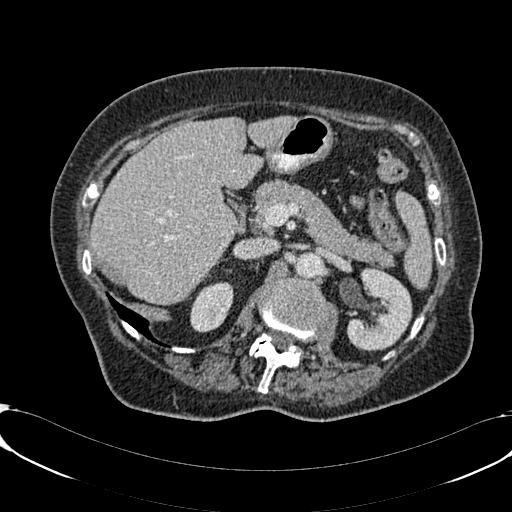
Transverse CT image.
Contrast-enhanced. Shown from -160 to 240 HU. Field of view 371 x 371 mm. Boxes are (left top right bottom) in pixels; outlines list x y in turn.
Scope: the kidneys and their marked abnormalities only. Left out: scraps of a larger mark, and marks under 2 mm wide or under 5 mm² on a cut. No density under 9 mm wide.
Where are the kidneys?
Right kidney tissue: outline (223 282 229 284 233 292 233 301 227 312 225 319 221 325 212 331 200 332 195 330 192 326 190 319 190 309 193 302 204 287), at the level of its upper pole. Left kidney tissue: outline (367 268 386 273 396 279 410 292 412 301 413 316 411 323 405 333 393 346 379 351 364 351 353 345 348 337 348 325 352 319 360 320 366 326 371 329 373 329 377 325 379 313 387 313 390 308 390 304 387 301 381 297 374 298 365 286 362 280 362 274 363 271); the slice crosses its interpolar region.
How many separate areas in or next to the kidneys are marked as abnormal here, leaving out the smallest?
None.
No focal abnormality is marked in either kidney on this image.